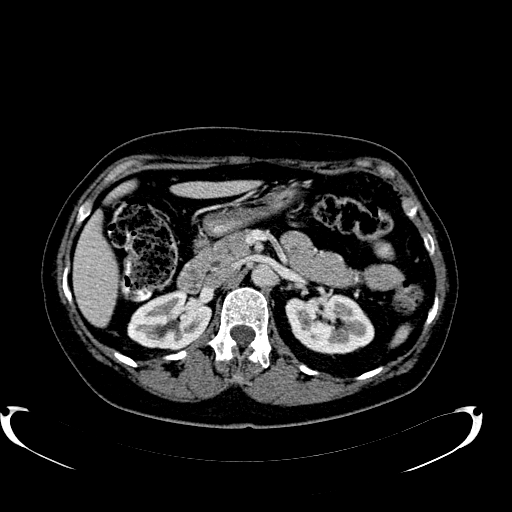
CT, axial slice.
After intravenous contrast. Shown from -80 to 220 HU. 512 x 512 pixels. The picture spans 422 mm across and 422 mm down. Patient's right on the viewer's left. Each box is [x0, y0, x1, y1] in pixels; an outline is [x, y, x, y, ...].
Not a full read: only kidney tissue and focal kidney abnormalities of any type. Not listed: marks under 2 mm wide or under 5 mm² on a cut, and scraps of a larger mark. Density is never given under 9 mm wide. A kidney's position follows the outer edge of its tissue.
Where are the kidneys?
Right kidney tissue: [127, 290, 213, 352]; the slice crosses its middle third. The left renal parenchyma is at [283, 294, 376, 355].
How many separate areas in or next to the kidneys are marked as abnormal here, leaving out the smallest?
None.
No lesion is recorded in either kidney on this cut.